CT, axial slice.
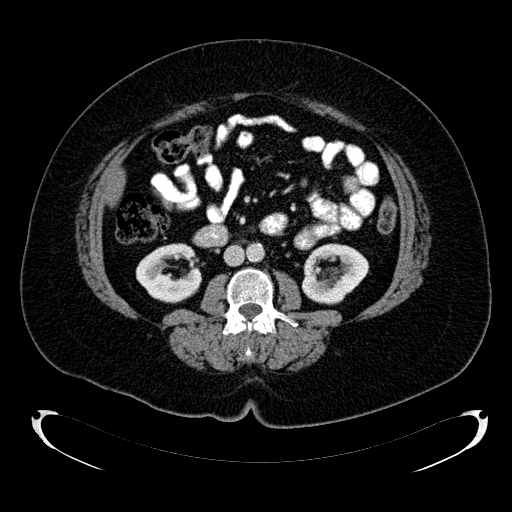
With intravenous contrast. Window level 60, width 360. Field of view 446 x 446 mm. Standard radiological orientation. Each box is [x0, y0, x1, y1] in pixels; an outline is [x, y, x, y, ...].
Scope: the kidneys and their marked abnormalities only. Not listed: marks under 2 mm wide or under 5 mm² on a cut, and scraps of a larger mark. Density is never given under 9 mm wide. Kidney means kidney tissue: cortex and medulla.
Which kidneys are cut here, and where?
Right kidney [135, 243, 203, 304]. Left kidney [300, 242, 371, 306].
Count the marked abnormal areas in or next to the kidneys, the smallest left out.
None.
No focal abnormality is marked in either kidney on this image.